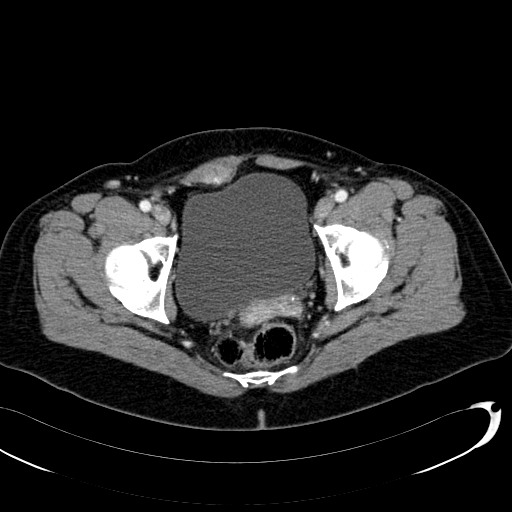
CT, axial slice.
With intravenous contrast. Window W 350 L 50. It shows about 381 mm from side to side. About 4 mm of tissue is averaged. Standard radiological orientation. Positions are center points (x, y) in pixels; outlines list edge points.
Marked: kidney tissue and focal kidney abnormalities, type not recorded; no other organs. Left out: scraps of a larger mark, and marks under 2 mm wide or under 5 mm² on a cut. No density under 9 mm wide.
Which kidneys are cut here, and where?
This slice is about 13 cm below the level of the kidneys and shows no kidney.
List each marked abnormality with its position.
None.